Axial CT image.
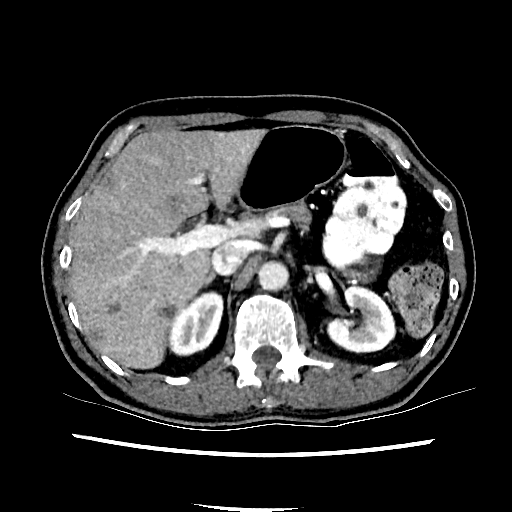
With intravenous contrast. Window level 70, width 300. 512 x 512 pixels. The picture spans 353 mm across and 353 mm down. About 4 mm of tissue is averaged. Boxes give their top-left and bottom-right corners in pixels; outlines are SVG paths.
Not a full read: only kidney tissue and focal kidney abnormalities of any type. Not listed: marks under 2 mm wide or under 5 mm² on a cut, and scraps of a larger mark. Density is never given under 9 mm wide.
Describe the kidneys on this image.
Right kidney tissue: outline M207 293L219 294L220 298L224 302L223 315L221 317L218 332L213 337L212 342L203 350L195 351L189 355H178L171 347L170 341L171 329L173 328L174 321L176 320L177 315L181 310L185 309L197 297Z, cut through its upper third. Left kidney tissue: outline M351 286L366 287L367 289L376 293L386 303L389 307L390 312L392 313L393 321L395 322V335L390 340L389 344L381 350L373 352L350 351L346 348L341 347L340 345L335 344L328 334V323L333 321L334 319H341L346 325L351 326L353 328H356L360 324L361 319L363 318L360 311L357 309H352L345 300V290H347L348 287Z; the slice crosses its middle third.
No abnormality is recorded in either kidney on this cut.